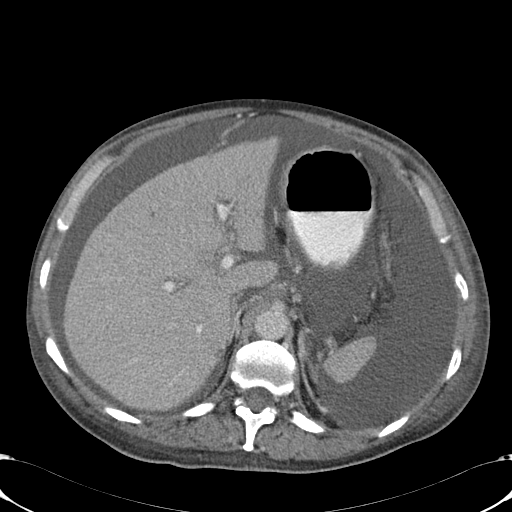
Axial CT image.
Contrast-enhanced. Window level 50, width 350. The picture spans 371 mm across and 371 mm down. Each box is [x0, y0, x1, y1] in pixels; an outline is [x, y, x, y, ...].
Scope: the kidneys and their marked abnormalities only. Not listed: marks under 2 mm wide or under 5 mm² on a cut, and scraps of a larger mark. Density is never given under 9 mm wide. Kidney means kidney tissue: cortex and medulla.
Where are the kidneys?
This slice is less than 3 cm above the level of the kidneys and shows no kidney.
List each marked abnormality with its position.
None.